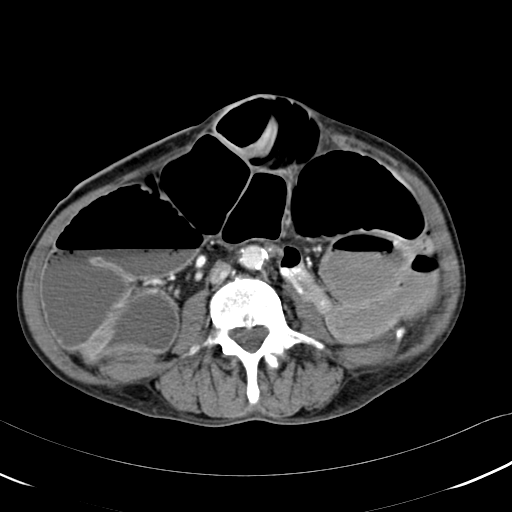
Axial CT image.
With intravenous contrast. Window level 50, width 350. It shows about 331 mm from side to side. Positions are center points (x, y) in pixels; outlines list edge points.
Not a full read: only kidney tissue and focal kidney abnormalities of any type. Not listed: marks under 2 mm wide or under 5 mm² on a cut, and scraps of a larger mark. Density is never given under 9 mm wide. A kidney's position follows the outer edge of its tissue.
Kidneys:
This slice is about 4 cm below the level of the kidneys and shows no kidney.